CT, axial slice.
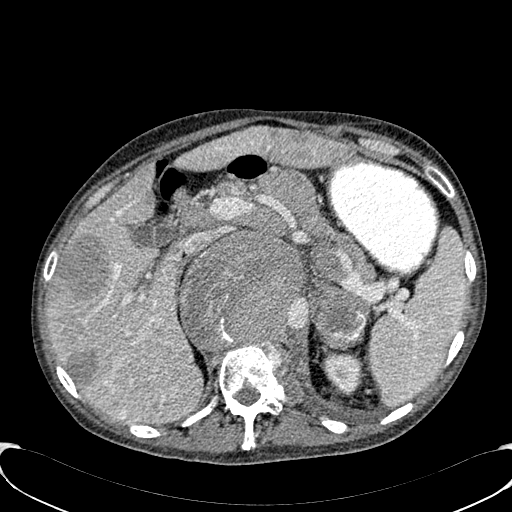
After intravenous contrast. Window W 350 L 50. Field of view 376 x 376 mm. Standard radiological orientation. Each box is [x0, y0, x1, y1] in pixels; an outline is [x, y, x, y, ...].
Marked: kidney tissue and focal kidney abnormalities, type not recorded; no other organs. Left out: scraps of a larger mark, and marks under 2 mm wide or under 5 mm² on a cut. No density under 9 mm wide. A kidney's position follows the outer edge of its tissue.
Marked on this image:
No right kidney on this image. Left kidney [325, 355, 362, 394], cut through its upper third.
No focal abnormality is marked in the left kidney on this image.